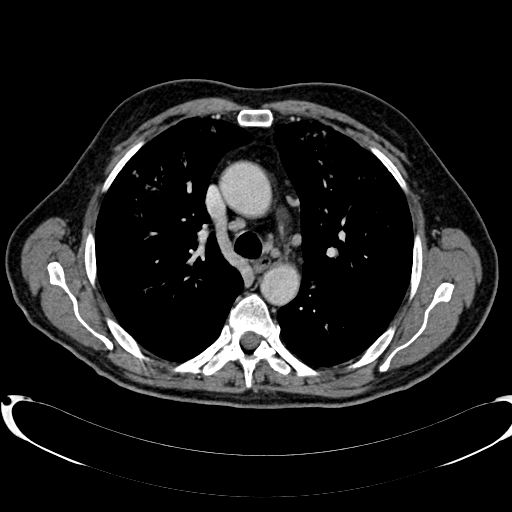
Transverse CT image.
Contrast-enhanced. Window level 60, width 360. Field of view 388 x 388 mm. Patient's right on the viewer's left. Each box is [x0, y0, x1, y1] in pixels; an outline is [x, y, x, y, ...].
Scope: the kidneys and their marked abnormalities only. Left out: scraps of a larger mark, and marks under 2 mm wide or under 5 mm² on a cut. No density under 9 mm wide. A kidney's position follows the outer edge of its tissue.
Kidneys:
The slice lies above the level of the kidneys, by about 20 cm; no kidney tissue is cut.